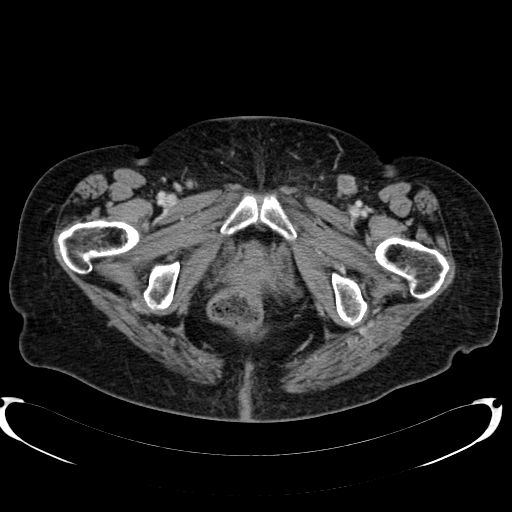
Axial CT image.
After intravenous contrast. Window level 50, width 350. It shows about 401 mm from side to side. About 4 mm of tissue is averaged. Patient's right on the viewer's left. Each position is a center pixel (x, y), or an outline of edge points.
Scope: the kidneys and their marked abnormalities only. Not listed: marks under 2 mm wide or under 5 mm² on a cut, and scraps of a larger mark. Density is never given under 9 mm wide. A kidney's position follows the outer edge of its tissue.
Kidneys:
No kidney is on this slice, which lies about 17 cm below the level of the kidneys.